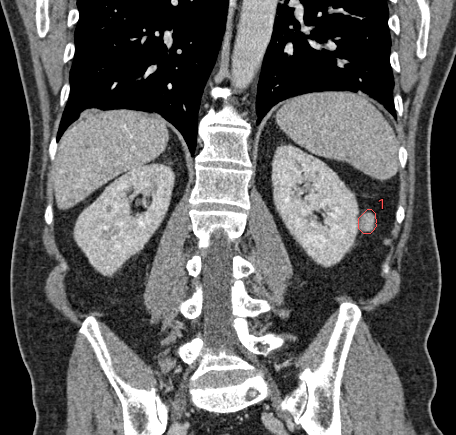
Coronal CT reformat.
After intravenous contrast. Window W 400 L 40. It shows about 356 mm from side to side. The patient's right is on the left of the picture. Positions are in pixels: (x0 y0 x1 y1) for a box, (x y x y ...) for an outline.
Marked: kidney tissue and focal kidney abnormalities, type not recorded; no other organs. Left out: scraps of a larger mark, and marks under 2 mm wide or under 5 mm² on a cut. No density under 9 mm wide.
Right kidney (71 162 175 277). The left renal parenchyma is at (271 143 361 267).
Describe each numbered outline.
1. 17 x 13 mm abnormality of the left kidney, lateral part, mean about 95 HU, darker than the nearby kidney tissue (about 125 HU).